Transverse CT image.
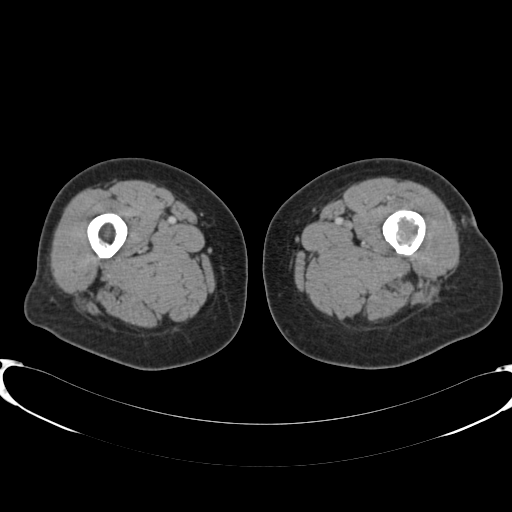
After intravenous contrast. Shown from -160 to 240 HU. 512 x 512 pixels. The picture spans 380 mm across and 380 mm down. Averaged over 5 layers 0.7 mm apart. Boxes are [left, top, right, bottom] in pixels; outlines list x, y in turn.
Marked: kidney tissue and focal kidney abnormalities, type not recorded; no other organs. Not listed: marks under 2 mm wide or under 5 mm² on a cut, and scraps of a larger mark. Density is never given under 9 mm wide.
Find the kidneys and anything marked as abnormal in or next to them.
The slice lies below the level of the kidneys, by roughly 29 cm; no kidney tissue is cut.